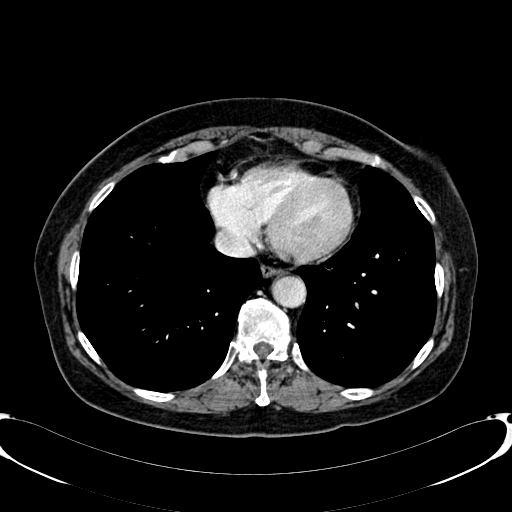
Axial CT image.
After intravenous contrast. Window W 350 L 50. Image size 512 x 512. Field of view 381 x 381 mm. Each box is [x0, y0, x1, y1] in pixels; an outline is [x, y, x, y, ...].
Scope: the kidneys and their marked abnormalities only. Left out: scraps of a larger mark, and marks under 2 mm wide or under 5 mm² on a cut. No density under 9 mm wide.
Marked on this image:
The slice lies above the level of the kidney, by about 6 cm; no kidney tissue is cut.